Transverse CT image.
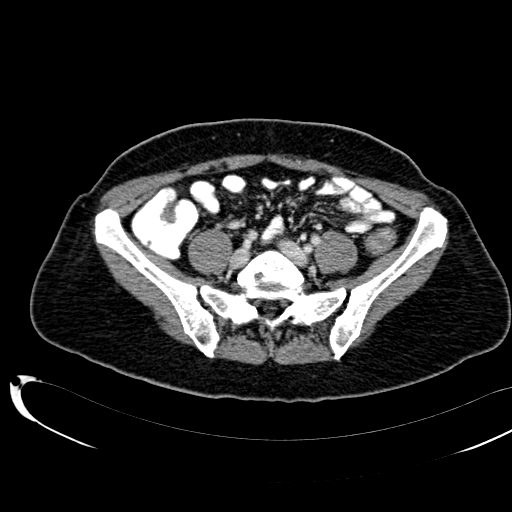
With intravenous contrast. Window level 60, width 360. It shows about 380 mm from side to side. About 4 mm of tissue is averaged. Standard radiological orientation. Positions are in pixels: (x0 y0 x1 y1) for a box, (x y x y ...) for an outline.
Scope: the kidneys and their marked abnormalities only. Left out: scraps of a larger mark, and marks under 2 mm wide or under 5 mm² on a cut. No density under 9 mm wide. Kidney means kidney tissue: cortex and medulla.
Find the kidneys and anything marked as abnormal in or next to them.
No kidney is on this slice, which lies about 5 cm below the level of the kidneys.